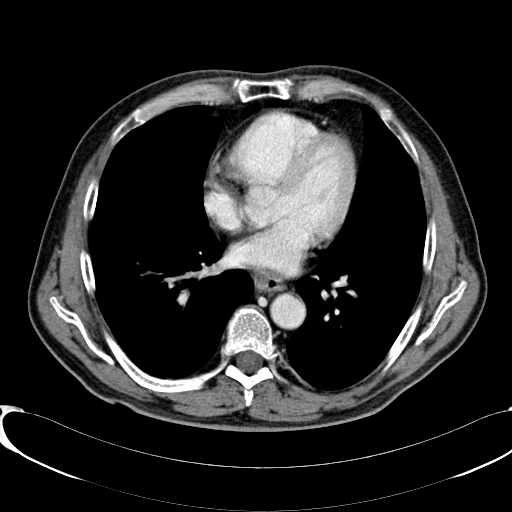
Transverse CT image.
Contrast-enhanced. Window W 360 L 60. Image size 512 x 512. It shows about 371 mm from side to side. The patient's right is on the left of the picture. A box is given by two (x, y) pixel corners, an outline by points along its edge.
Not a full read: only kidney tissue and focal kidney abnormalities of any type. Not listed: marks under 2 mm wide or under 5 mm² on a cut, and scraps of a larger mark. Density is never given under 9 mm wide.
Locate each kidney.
No kidney is on this slice, which lies roughly 11 cm above the level of the kidneys.
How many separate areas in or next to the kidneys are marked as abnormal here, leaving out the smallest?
None.